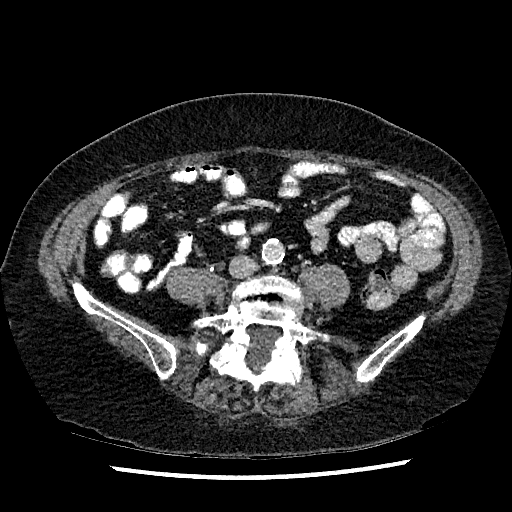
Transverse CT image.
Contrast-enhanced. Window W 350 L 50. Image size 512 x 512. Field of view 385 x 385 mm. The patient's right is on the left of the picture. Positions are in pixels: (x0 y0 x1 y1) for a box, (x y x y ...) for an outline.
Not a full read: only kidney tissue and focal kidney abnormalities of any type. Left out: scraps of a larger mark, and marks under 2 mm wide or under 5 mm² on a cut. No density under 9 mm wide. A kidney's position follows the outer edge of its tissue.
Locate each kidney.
This slice is about 4 cm below the level of the kidneys and shows no kidney.
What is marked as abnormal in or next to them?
None.